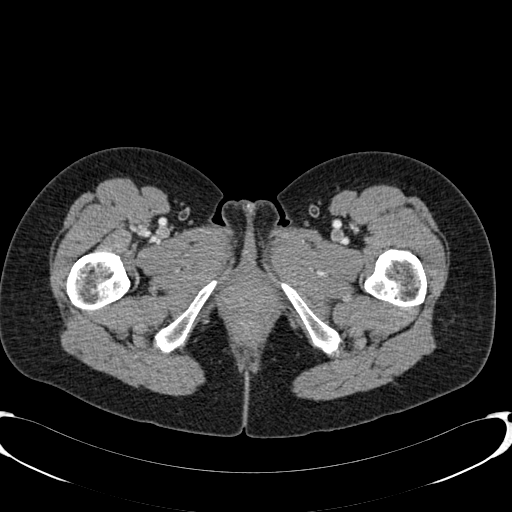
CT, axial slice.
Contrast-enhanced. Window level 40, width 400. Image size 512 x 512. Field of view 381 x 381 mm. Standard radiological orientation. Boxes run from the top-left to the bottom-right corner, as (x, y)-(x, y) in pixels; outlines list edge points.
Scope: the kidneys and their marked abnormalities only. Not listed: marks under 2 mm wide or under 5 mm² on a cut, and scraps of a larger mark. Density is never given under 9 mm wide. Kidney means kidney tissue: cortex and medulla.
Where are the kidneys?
This slice is about 24 cm below the level of the kidneys and shows no kidney.
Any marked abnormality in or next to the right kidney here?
No.
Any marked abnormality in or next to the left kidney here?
No.